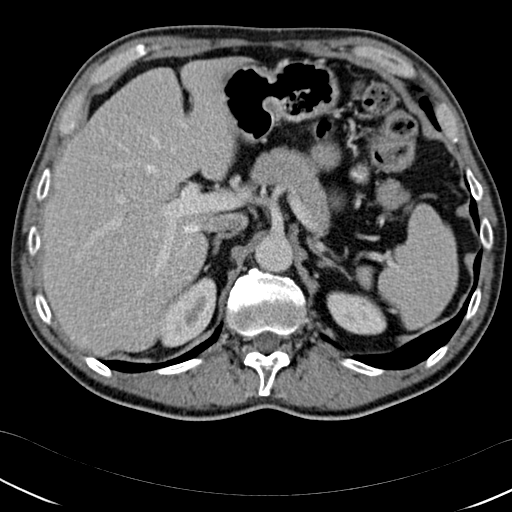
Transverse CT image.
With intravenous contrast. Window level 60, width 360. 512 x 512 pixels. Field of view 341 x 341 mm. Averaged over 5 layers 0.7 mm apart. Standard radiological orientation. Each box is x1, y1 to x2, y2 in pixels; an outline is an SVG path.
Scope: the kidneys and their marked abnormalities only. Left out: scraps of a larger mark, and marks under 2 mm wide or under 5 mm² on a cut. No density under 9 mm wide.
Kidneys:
Right kidney tissue: x1=157 y1=276 x2=218 y2=349; the slice crosses its upper pole. Left kidney x1=325 y1=291 x2=388 y2=337; the slice crosses its upper pole.
No focal abnormality is marked in either kidney on this image.